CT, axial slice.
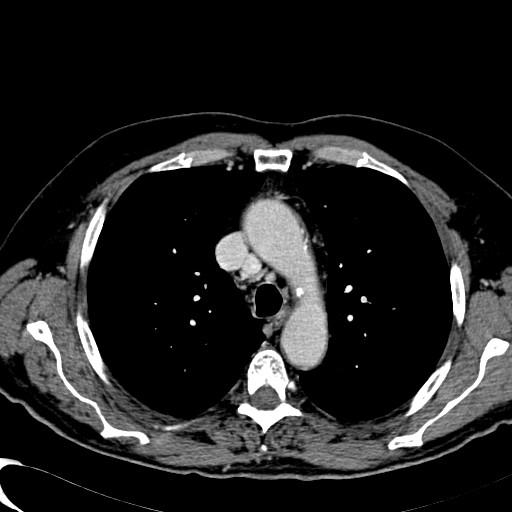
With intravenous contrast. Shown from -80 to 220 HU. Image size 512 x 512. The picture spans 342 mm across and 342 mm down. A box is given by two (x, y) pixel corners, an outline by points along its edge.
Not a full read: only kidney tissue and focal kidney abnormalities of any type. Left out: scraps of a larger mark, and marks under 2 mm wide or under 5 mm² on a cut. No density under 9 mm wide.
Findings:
No kidney is on this slice, which lies roughly 19 cm above the level of the kidneys.